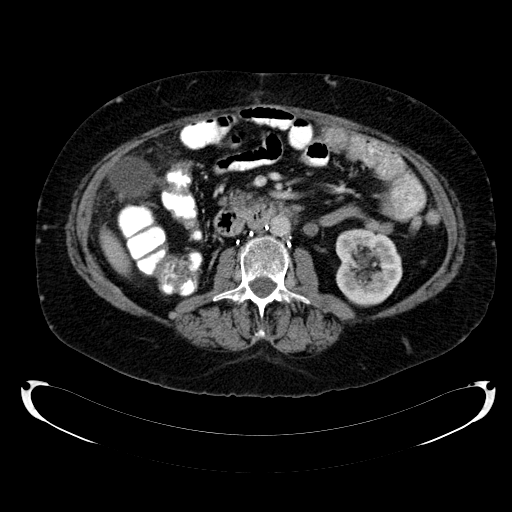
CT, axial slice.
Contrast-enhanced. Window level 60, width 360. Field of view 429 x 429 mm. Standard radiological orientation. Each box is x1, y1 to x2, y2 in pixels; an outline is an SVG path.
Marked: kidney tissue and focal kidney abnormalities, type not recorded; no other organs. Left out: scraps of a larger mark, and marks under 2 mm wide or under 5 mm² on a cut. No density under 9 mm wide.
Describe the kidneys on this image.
There is no right kidney. Left kidney tissue: outline M352 229H366L375 234H382L387 236L394 242L396 250L400 254L402 264L401 280L394 291L381 303L372 304L371 306H359L358 304L348 300L344 293L340 290L337 283L336 275L341 265V261L337 254V249L335 248V245L337 244L338 236L341 233L345 232L346 230Z.
[{"finding": "area marked in the renal sinus", "kidney": "left", "notes": "only its edge is cut here; possibly part of the collecting system rather than a lesion", "location": "x1=355 y1=253 x2=370 y2=277"}]